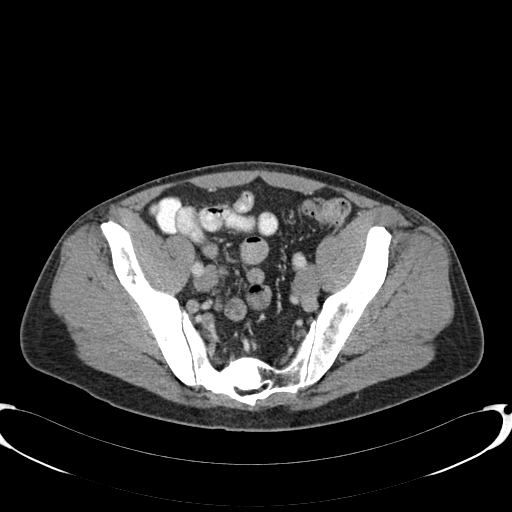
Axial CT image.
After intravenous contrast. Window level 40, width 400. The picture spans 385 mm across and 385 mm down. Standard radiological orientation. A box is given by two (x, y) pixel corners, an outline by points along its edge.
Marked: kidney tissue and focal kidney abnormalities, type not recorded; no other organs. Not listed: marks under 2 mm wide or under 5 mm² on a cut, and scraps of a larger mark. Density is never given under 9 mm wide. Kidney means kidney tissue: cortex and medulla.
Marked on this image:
No kidney is on this slice, which lies about 10 cm below the level of the kidneys.